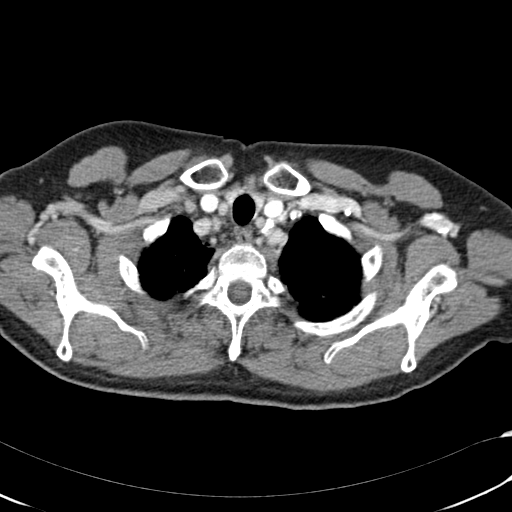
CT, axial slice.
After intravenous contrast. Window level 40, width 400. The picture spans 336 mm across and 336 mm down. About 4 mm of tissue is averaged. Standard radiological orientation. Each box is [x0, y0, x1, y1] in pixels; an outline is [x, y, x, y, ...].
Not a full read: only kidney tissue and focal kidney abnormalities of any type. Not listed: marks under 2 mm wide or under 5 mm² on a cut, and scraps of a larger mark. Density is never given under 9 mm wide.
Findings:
The slice lies above the level of the kidneys, by roughly 24 cm; no kidney tissue is cut.